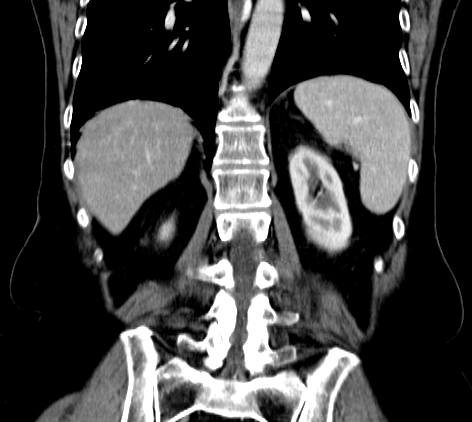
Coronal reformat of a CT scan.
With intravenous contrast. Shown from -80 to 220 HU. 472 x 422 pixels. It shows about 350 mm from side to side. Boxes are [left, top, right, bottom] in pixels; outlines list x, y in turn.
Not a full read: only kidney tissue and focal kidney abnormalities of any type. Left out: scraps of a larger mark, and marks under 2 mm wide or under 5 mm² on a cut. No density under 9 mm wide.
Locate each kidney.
Right kidney tissue: outline [167, 220, 172, 220, 175, 223, 175, 228, 170, 239, 165, 243, 160, 240, 159, 237, 162, 226]. Left kidney tissue: outline [301, 144, 306, 144, 314, 148, 325, 156, 330, 161, 332, 166, 335, 168, 342, 182, 343, 191, 345, 194, 350, 214, 352, 232, 346, 247, 339, 251, 331, 251, 326, 249, 308, 236, 303, 218, 297, 207, 290, 175, 290, 157, 296, 147].
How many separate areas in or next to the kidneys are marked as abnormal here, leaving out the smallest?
None to list on this cut.